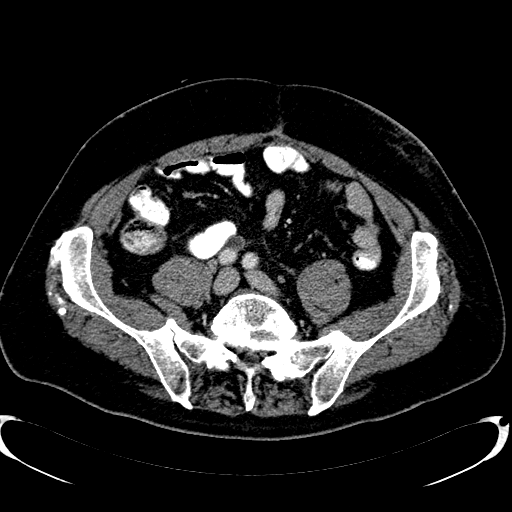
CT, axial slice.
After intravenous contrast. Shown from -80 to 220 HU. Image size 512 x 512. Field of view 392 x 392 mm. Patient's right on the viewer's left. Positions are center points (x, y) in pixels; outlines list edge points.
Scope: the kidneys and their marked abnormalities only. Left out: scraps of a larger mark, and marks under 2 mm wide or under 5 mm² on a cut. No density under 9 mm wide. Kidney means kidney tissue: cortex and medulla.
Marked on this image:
This slice is roughly 4 cm below the level of the kidneys and shows no kidney.